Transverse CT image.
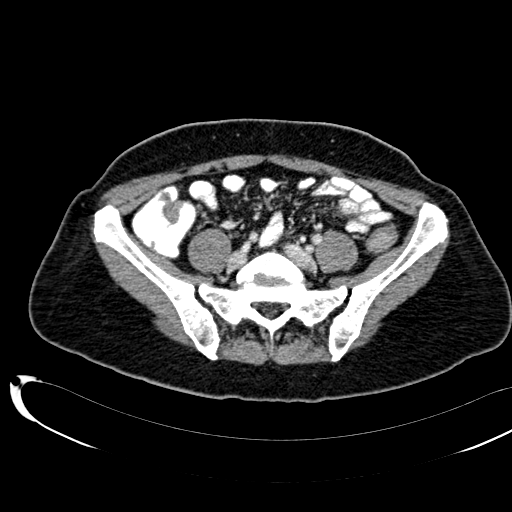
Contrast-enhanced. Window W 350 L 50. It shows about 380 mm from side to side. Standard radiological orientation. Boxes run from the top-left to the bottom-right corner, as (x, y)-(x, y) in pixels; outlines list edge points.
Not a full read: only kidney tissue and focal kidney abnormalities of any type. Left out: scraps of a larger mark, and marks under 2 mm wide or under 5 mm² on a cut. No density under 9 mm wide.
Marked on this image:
This slice is roughly 6 cm below the level of the kidneys and shows no kidney.